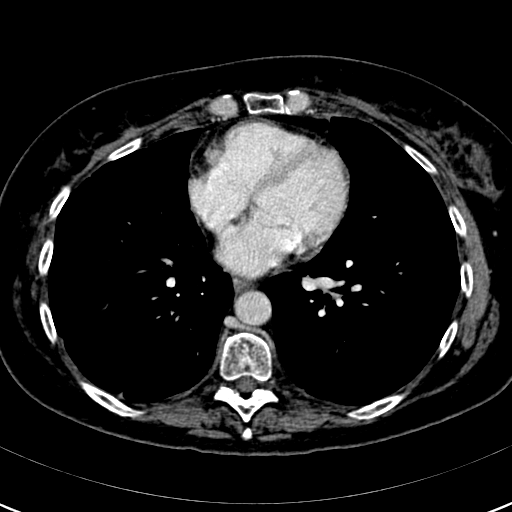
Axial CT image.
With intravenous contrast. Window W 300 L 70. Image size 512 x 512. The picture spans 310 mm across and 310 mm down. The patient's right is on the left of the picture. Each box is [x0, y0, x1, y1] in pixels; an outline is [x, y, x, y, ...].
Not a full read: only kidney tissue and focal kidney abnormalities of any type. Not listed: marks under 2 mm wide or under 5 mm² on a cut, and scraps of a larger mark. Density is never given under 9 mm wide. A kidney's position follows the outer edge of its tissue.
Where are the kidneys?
No kidney is on this slice, which lies about 9 cm above the level of the kidneys.
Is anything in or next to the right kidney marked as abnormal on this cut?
No.
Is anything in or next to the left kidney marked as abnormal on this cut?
No.